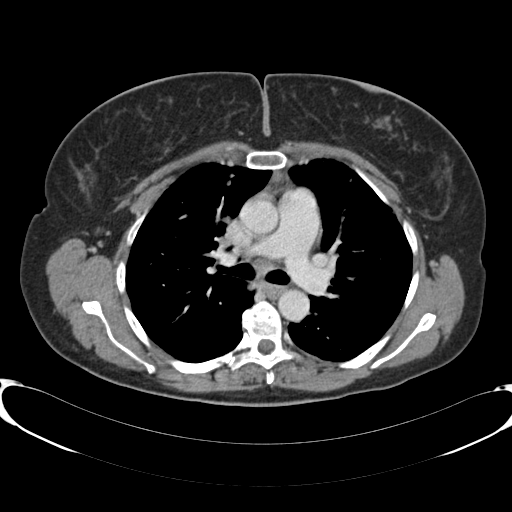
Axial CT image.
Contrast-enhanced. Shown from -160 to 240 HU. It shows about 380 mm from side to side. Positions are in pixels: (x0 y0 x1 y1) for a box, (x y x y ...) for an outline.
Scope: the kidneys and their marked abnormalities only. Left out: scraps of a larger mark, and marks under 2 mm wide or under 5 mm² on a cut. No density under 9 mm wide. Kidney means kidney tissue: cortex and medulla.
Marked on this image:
No kidney is on this slice, which lies roughly 12 cm above the level of the kidneys.